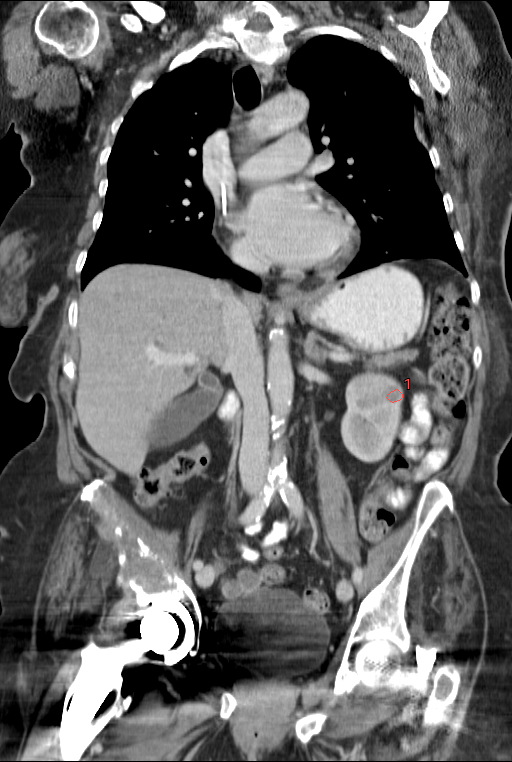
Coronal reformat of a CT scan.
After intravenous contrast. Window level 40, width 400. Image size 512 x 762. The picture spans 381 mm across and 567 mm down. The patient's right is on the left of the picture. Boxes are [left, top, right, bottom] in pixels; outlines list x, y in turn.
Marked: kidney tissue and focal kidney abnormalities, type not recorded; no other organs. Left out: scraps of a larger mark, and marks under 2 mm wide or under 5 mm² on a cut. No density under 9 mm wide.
No right kidney on this image. Left kidney [340, 372, 404, 466].
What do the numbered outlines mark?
1. 10 x 6 mm focal lesion of the left kidney, lateral part.